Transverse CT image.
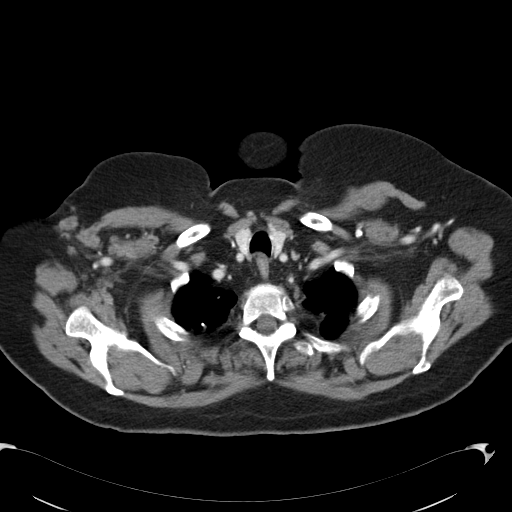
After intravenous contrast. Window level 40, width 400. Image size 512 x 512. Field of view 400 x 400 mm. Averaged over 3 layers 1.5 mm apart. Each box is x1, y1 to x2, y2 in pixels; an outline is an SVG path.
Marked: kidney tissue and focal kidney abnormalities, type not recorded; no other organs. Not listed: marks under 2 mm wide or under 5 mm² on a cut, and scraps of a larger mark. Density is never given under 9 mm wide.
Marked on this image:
No kidney is on this slice, which lies roughly 23 cm above the level of the kidneys.